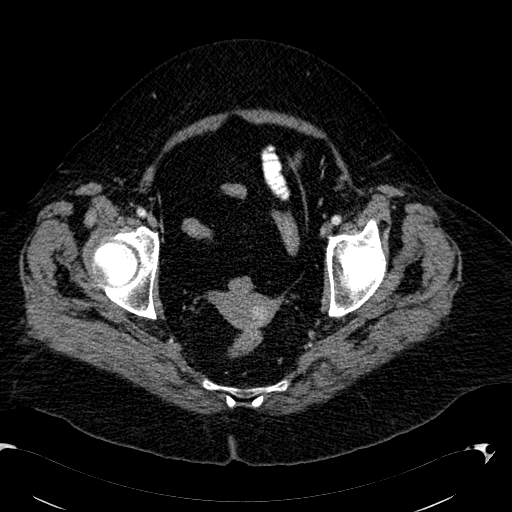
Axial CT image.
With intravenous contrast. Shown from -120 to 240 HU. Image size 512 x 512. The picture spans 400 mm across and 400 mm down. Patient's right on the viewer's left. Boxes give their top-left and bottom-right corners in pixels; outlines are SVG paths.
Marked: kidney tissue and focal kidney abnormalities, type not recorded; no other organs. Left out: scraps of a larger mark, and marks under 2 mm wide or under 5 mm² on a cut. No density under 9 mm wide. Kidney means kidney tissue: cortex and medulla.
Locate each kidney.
No kidney is on this slice, which lies about 15 cm below the level of the kidneys.
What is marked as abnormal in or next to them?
None.